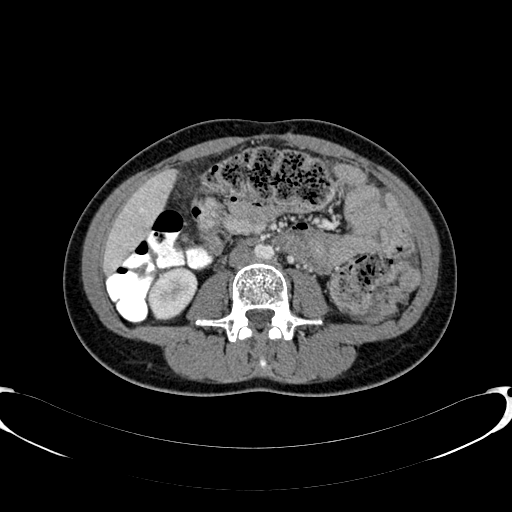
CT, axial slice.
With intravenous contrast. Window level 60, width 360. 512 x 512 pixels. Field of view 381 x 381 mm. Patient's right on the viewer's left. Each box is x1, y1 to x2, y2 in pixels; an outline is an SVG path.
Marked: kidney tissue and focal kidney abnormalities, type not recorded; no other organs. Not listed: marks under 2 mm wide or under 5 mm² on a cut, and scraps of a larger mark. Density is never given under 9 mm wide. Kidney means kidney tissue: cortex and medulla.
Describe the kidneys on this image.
The right renal parenchyma is at x1=148 y1=266 x2=198 y2=320, cut through its lower pole. The left kidney is not seen on this cut.
No focal abnormality is recorded in the right kidney on this cut.